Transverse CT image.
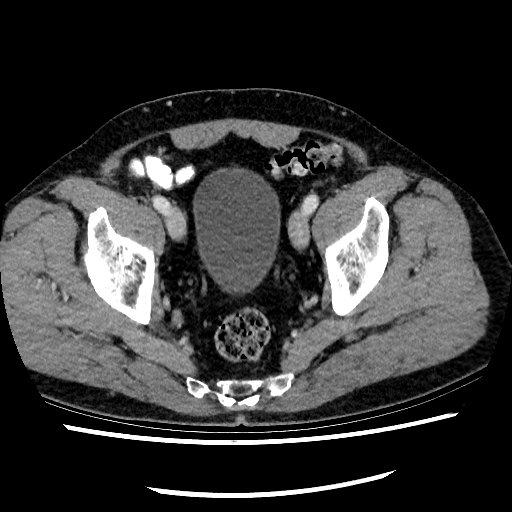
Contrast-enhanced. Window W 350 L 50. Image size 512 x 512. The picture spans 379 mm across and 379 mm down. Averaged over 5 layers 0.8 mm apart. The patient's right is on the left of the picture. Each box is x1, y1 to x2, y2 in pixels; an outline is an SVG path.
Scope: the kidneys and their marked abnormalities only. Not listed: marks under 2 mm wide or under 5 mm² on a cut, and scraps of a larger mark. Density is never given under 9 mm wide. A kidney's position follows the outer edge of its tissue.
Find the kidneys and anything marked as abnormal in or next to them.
This slice is roughly 15 cm below the level of the kidneys and shows no kidney.